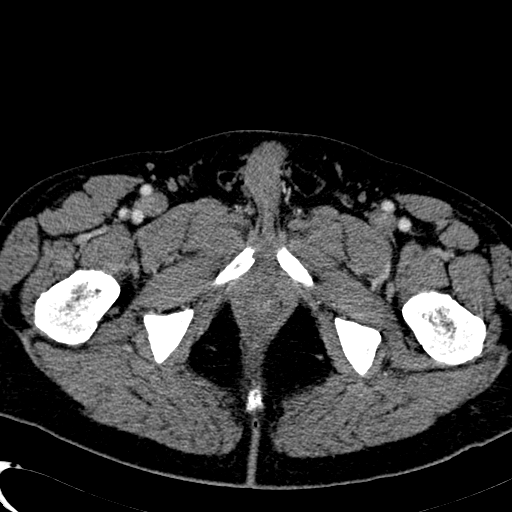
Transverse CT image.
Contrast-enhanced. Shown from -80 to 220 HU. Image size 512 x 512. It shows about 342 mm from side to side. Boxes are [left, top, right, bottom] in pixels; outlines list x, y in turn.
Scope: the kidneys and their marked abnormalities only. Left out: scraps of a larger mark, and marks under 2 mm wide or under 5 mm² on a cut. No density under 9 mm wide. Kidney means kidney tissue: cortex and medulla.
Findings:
This slice is about 19 cm below the level of the kidneys and shows no kidney.